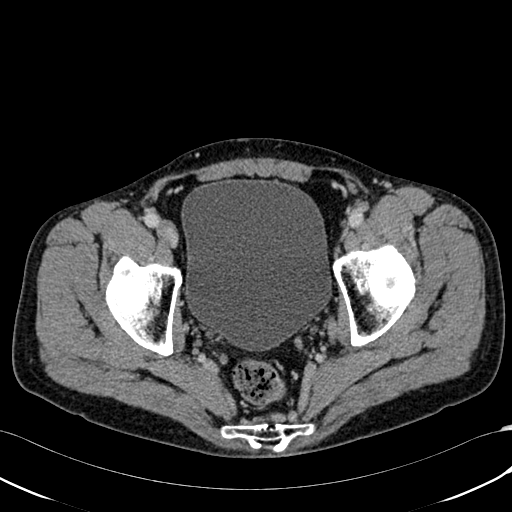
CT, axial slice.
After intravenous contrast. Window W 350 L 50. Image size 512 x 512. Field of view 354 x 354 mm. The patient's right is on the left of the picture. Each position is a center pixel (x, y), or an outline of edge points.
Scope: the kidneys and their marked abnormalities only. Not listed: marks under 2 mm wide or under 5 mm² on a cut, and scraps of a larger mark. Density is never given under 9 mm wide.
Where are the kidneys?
This slice is about 14 cm below the level of the kidneys and shows no kidney.
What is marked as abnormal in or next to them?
None.